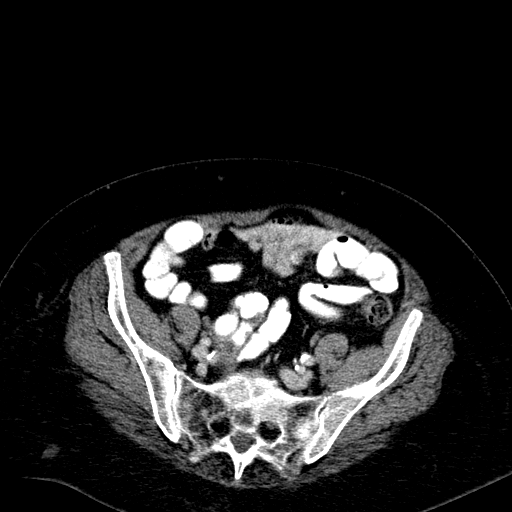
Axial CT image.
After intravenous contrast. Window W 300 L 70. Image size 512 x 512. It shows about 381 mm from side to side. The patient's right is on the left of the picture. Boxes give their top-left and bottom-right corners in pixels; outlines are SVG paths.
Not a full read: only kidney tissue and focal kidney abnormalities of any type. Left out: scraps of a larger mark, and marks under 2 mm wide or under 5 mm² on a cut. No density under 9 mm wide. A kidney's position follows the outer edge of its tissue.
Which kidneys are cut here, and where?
No kidney is on this slice, which lies about 8 cm below the level of the kidneys.
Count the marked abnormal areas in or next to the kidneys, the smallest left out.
None.